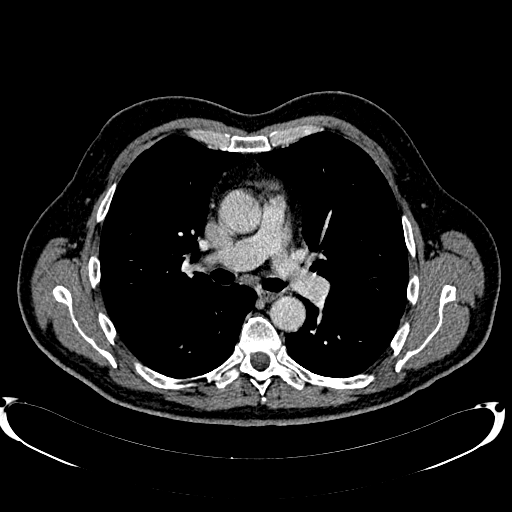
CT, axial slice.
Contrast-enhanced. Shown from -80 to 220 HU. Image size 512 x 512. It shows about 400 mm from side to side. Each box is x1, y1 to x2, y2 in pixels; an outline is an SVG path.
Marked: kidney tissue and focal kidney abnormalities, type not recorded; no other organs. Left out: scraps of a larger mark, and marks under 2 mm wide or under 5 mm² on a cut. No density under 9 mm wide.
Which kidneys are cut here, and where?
No kidney is on this slice, which lies roughly 13 cm above the level of the kidneys.
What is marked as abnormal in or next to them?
None.